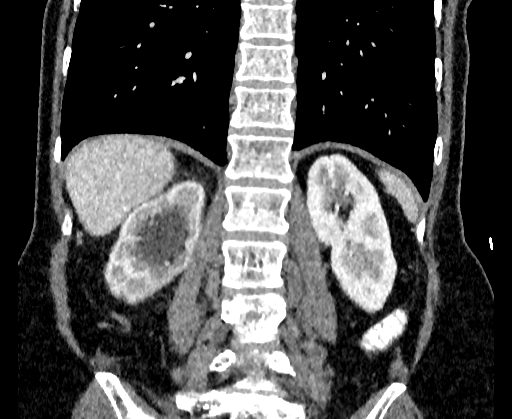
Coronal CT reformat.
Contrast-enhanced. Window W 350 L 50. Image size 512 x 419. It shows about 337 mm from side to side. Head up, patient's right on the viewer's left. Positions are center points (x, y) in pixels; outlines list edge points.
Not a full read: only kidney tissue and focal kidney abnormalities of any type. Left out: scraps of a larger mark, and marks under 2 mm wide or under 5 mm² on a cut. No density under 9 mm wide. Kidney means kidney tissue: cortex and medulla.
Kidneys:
Right kidney tissue: outline (187, 180) (196, 180) (202, 185) (205, 192) (205, 200) (204, 214) (202, 217) (201, 236) (199, 238) (198, 245) (188, 264) (187, 269) (168, 286) (162, 288) (153, 297) (137, 305) (130, 305) (122, 299) (116, 299) (109, 291) (108, 284) (105, 279) (105, 269) (109, 261) (111, 251) (120, 236) (120, 231) (122, 229) (123, 223) (128, 217) (128, 215) (143, 203) (148, 202) (162, 194) (165, 194) (173, 186) (181, 182) (185, 182). Left kidney tissue: outline (333, 154) (344, 155) (371, 182) (380, 198) (381, 206) (383, 208) (387, 224) (389, 226) (390, 241) (392, 243) (393, 254) (397, 262) (398, 274) (397, 279) (395, 281) (395, 285) (386, 304) (382, 310) (375, 313) (369, 313) (363, 310) (343, 291) (333, 271) (333, 264) (331, 262) (331, 253) (333, 251) (328, 245) (324, 245) (319, 238) (319, 235) (314, 228) (313, 221) (311, 219) (310, 212) (308, 209) (307, 186) (308, 173) (310, 171) (310, 168) (314, 162) (321, 156).
No focal abnormality is marked in either kidney on this image.